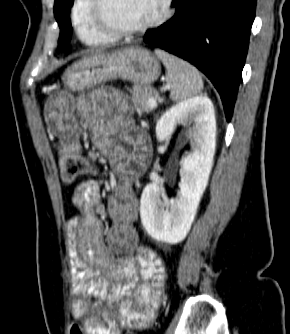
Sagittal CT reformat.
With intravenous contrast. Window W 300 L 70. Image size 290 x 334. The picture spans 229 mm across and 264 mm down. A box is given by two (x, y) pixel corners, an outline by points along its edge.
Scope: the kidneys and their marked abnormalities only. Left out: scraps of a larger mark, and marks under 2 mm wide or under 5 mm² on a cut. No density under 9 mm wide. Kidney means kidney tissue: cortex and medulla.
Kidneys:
Left kidney (139, 95)-(218, 245).
No focal lesion is recorded in the left kidney on this cut.